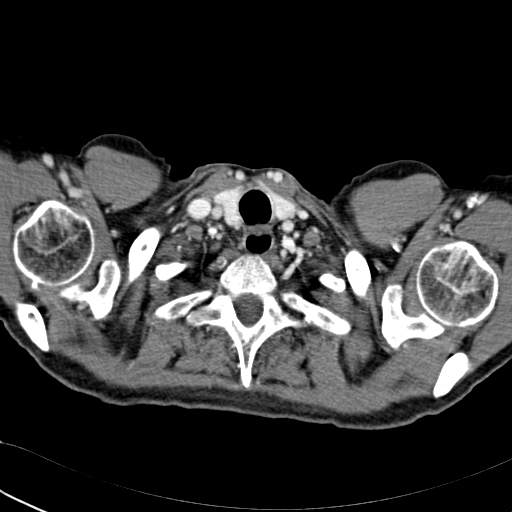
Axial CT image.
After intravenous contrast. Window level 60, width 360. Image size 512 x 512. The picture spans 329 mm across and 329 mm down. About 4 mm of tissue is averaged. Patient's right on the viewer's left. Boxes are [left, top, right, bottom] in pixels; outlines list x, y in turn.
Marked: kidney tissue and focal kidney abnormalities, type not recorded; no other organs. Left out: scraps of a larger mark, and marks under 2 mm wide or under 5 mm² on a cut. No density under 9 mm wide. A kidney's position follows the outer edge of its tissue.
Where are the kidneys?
The slice lies above the level of the kidney, by about 27 cm; no kidney tissue is cut.
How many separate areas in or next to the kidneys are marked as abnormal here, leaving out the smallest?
None.